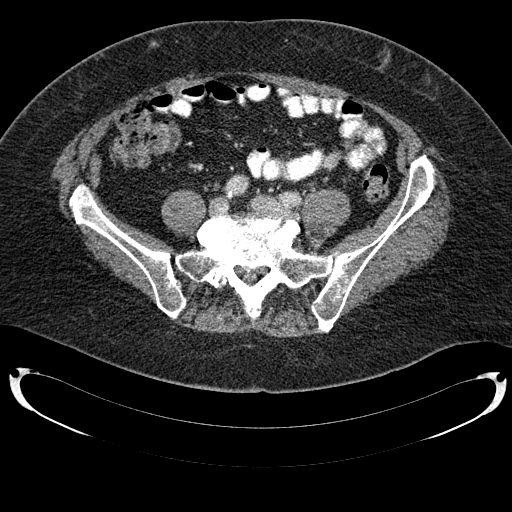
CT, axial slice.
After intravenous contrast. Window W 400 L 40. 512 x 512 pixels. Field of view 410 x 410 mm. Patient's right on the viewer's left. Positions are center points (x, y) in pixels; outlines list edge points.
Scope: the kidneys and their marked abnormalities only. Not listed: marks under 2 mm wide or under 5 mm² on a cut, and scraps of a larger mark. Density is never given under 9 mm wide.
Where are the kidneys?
The slice lies below the level of the kidney, by about 3 cm; no kidney tissue is cut.
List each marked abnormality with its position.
None.